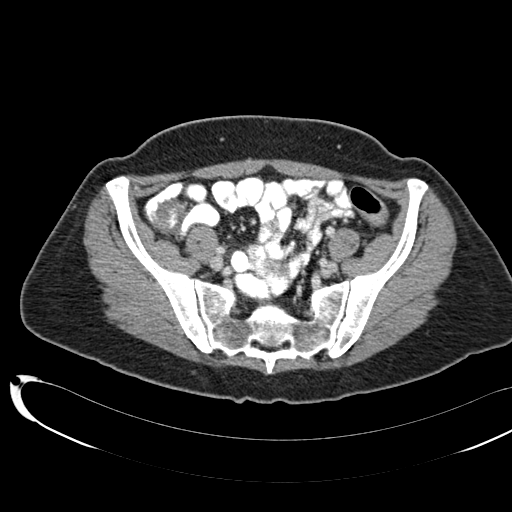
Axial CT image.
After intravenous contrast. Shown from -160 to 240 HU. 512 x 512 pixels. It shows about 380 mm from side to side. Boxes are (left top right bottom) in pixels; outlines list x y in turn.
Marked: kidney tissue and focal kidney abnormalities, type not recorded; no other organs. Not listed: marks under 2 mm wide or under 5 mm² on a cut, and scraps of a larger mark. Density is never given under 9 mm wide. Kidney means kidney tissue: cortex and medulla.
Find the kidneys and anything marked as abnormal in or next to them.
The slice lies below the level of the kidneys, by roughly 9 cm; no kidney tissue is cut.